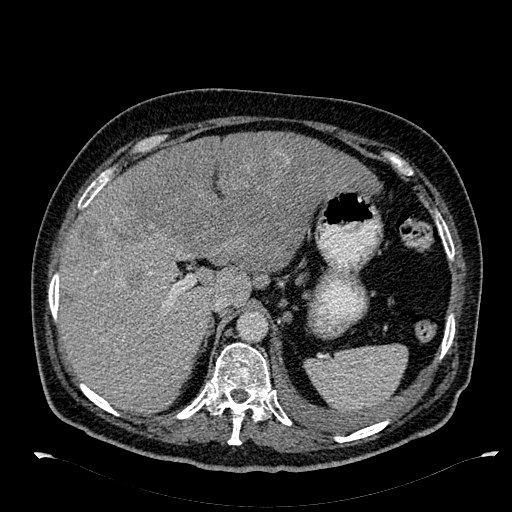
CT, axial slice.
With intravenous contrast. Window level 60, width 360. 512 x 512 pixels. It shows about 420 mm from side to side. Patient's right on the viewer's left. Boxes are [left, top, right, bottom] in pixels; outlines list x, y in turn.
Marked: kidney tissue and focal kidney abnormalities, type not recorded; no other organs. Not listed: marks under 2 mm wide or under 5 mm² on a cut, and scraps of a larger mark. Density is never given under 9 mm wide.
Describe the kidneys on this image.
This slice is less than 3 cm above the level of the kidneys and shows no kidney.